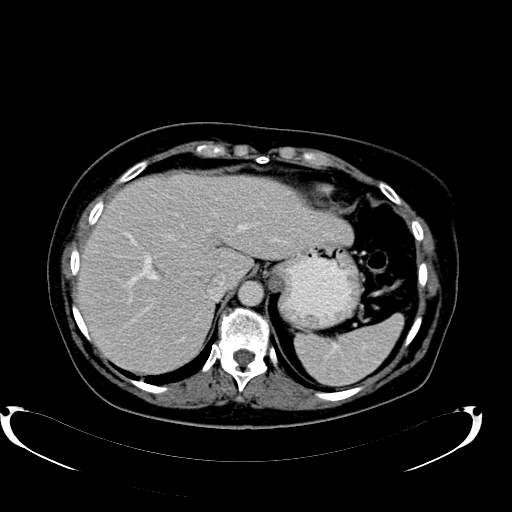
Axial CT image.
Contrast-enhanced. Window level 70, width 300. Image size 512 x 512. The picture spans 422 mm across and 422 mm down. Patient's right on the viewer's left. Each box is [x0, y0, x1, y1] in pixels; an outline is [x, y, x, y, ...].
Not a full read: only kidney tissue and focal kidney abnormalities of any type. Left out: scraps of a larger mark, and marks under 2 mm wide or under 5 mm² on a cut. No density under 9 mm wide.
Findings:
This slice is less than 3 cm above the level of the kidneys and shows no kidney.